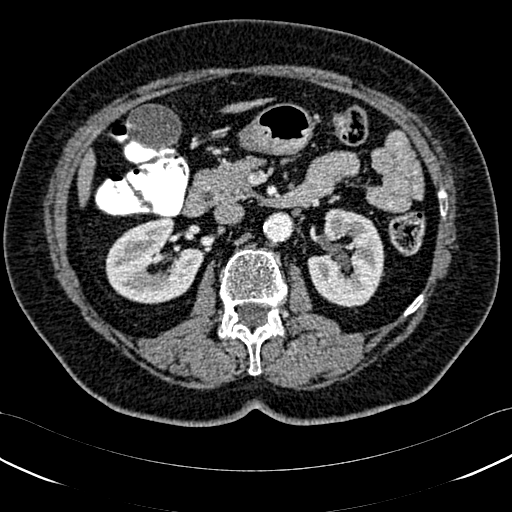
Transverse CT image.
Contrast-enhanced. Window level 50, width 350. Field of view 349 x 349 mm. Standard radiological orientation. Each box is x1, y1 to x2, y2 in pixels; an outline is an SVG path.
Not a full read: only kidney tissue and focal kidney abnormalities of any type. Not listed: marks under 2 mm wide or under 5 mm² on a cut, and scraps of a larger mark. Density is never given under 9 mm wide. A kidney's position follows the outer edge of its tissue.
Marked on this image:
Right kidney tissue: outline M163 219L172 220V233L170 234L166 244L161 247L158 254H155L153 256V263L147 269L148 272L151 274L168 273L175 265L176 261L179 259L180 254L185 249H198L204 254V260L202 261L201 267L198 269L197 274L195 275L191 285L182 295L170 299L169 301H164L163 303L152 304L131 301L125 296L120 295L111 286L109 275L106 274V260L109 256L111 246L120 236L124 235L128 230L133 229L139 224L155 222L156 220Z, cut through its middle third. Left kidney tissue: outline M333 209H340L344 211H349L350 213L359 214L360 216L370 220L376 227L378 235L380 236L381 243L383 244V274L381 275L380 283L378 284L376 292L364 305H357L356 307H343L342 305L334 304L333 302L324 298L318 292L315 288L314 283L312 282L310 267L308 266V260L311 257H327L332 259L330 261L333 263H336L334 264L339 266L340 270L346 276H350L354 272V268L352 267L351 262L353 260L352 255L354 254L355 250L353 248H349L352 241L351 237L348 235H343L339 239L333 241L332 239L327 238L326 234L324 233V223L326 222L327 213Z.
No abnormality is recorded in either kidney on this cut.